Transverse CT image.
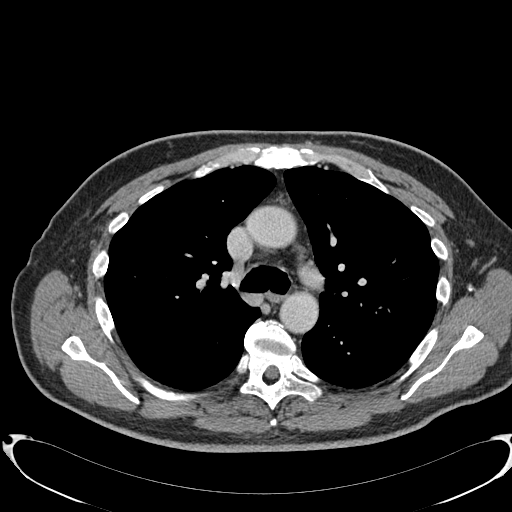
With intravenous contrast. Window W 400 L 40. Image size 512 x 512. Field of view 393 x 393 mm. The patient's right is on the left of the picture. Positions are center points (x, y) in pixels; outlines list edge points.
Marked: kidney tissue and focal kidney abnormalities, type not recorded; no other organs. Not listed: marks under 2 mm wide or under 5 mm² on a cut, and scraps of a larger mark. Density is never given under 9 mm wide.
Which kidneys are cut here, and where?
No kidney is on this slice, which lies roughly 20 cm above the level of the kidneys.
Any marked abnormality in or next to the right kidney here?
No.
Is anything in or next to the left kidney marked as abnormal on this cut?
No.